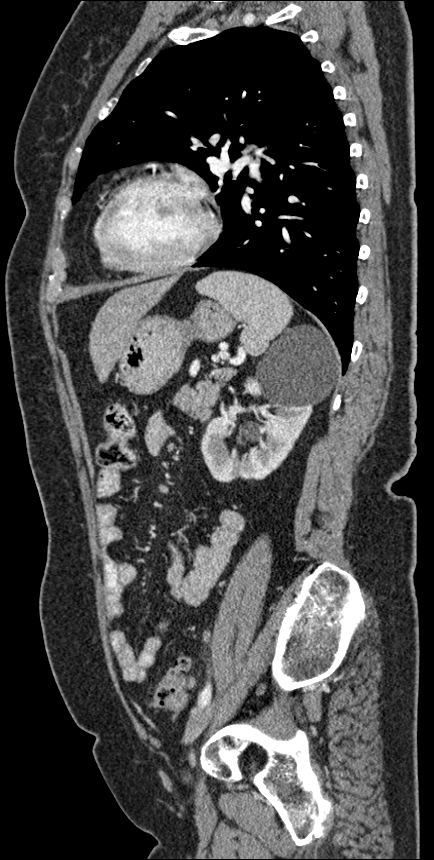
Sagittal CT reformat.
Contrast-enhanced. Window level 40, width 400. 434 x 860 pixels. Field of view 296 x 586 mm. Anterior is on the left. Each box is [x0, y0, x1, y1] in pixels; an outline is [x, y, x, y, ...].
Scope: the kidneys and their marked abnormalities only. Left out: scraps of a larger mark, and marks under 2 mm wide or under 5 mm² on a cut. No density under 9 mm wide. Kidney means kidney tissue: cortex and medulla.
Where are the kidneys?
Left kidney tissue: in two parts, outline [279, 405, 299, 408, 312, 406, 312, 412, 308, 421, 302, 430, 301, 434, 296, 440, 295, 444, 282, 461, 282, 463, 264, 478, 258, 480, 248, 480, 239, 477, 228, 483, 222, 483, 213, 478, 207, 466, 205, 465, 204, 458, 200, 450, 202, 438, 207, 430, 208, 424, 215, 418, 224, 416, 229, 418, 233, 422, 232, 432, 226, 442, 229, 446, 229, 449, 231, 451, 235, 450, 238, 453, 239, 457, 241, 458, 251, 450, 251, 447, 257, 444, 258, 446, 260, 444, 260, 440, 265, 438, 265, 436, 261, 432, 264, 422, 267, 419, 262, 413, 262, 408, 267, 407, 267, 409, 272, 414] and [244, 375, 264, 399].
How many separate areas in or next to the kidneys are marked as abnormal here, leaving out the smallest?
One.
- Focal abnormality of the left kidney, 6.0 x 5.2 cm, outline [302, 324, 312, 325, 318, 328, 327, 337, 334, 349, 338, 363, 338, 372, 334, 387, 326, 398, 321, 402, 310, 407, 297, 408, 272, 403, 266, 399, 258, 387, 256, 378, 256, 367, 266, 352, 280, 335, 291, 327]; about 10 HU inside, close to water in density, lower than the kidney tissue beside it (about 100 HU).